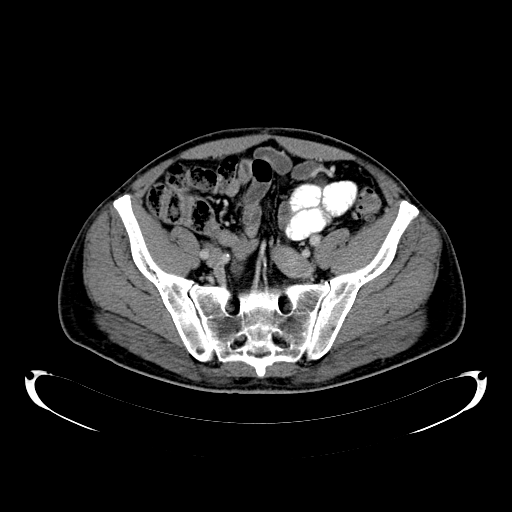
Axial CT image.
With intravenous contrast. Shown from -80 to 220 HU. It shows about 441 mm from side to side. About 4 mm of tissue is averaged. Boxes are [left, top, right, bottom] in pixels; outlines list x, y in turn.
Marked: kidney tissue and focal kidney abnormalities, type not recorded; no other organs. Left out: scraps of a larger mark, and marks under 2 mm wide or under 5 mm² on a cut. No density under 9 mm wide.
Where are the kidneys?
This slice is roughly 8 cm below the level of the kidneys and shows no kidney.
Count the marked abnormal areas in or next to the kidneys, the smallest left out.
None.